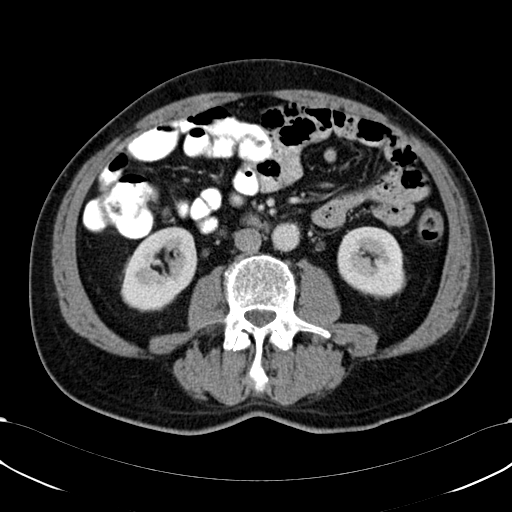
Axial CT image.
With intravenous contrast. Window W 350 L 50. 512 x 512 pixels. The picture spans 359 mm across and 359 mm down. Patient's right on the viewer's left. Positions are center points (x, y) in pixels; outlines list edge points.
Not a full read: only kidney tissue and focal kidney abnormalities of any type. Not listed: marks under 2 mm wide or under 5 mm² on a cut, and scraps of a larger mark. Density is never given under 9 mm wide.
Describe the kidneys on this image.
Right kidney tissue: outline (173, 227) (183, 228) (184, 230) (190, 232) (191, 236) (193, 237) (195, 245) (195, 254) (197, 255) (197, 264) (195, 265) (195, 272) (193, 278) (188, 283) (187, 287) (185, 287) (183, 290) (179, 292) (175, 296) (174, 300) (163, 309) (156, 309) (155, 311) (141, 311) (140, 309) (131, 307) (124, 301) (123, 293) (121, 291) (123, 290) (124, 275) (126, 274) (126, 267) (128, 261) (133, 256) (135, 250) (140, 246) (141, 242) (146, 240) (155, 232) (164, 230) (165, 228). Left kidney tissue: outline (362, 227) (374, 227) (389, 232) (395, 238) (398, 242) (399, 247) (401, 248) (402, 264) (404, 265) (405, 272) (405, 285) (401, 291) (397, 292) (391, 297) (377, 297) (376, 295) (371, 295) (367, 294) (366, 292) (359, 291) (356, 288) (352, 287) (350, 284) (348, 284) (342, 277) (341, 273) (339, 272) (339, 245) (341, 244) (345, 235) (349, 231) (356, 230) (357, 228), cut through its lower pole.
No focal abnormality is marked in either kidney on this image.